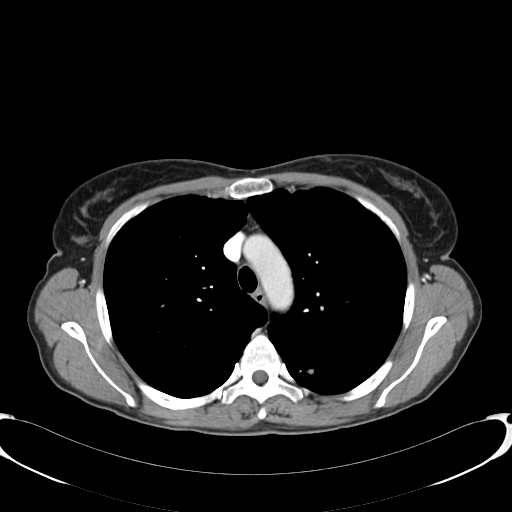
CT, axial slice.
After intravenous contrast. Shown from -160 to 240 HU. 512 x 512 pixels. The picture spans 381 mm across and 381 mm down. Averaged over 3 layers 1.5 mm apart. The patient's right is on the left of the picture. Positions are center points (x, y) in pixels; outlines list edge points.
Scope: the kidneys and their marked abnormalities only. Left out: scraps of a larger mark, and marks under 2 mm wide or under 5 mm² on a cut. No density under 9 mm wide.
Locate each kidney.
No kidney is on this slice, which lies roughly 20 cm above the level of the kidneys.
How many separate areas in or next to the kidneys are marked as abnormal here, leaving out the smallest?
None.